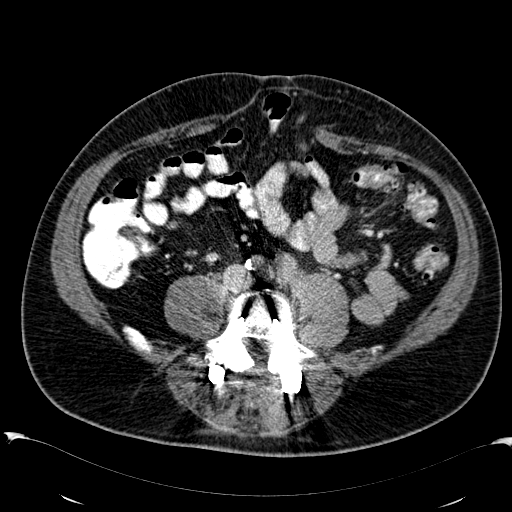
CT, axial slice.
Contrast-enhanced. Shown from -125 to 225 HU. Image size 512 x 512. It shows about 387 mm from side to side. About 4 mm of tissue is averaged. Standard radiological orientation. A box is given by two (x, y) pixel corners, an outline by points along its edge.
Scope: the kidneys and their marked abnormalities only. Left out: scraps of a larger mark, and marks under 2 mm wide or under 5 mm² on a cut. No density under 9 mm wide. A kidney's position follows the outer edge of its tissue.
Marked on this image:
This slice is about 3 cm below the level of the kidneys and shows no kidney.